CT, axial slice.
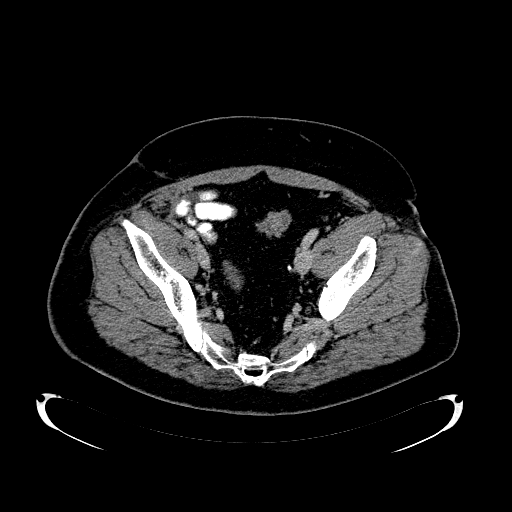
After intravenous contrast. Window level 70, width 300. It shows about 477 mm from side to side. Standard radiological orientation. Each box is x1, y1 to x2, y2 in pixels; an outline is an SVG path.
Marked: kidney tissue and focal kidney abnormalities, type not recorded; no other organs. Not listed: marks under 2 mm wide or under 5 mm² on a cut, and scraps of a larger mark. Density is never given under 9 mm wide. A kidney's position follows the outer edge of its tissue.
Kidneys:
The slice lies below the level of the kidneys, by about 15 cm; no kidney tissue is cut.